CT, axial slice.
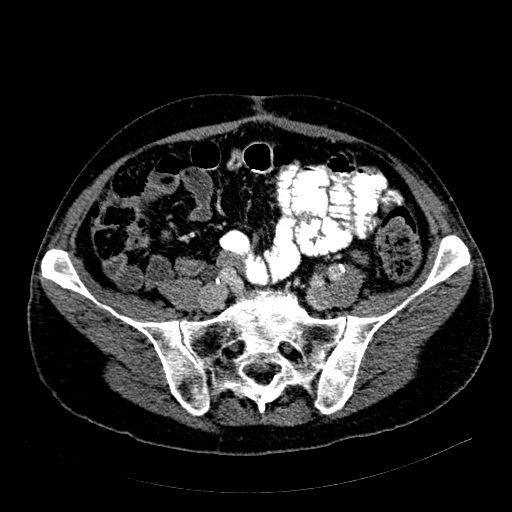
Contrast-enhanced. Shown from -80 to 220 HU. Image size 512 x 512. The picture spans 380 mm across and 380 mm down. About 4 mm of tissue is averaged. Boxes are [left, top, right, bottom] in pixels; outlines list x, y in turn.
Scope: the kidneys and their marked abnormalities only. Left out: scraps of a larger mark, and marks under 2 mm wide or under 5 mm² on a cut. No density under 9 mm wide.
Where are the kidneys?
The slice lies below the level of the kidneys, by roughly 6 cm; no kidney tissue is cut.
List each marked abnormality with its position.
None.